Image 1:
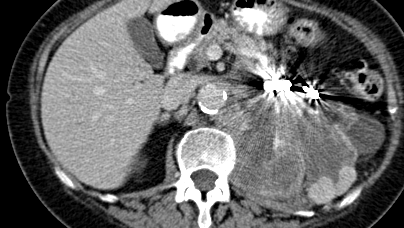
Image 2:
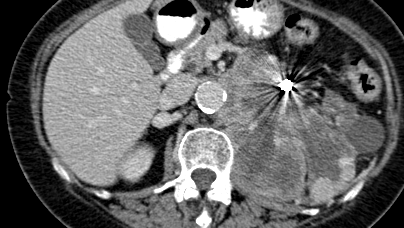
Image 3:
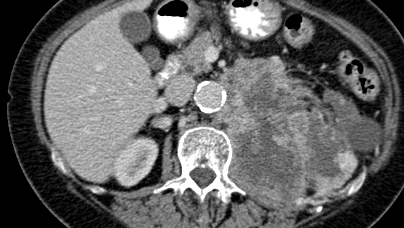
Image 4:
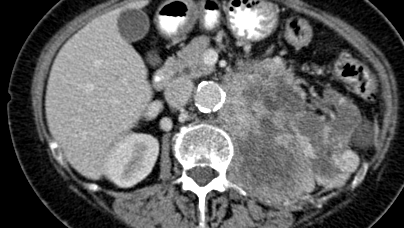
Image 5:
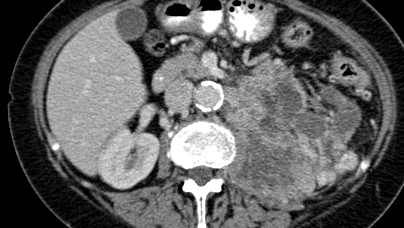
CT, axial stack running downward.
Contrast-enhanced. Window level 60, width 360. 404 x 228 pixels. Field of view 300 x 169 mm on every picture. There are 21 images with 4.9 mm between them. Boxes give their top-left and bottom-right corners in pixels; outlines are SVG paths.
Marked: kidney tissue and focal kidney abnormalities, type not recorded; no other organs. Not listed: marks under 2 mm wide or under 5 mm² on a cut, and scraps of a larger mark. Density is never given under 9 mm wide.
The right kidney comes into view on image 2. On image 5, right kidney x1=96 y1=126 x2=162 y2=192. No focal abnormality is marked on images 1 to 5.
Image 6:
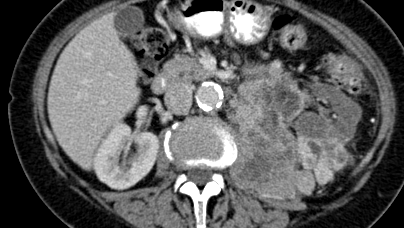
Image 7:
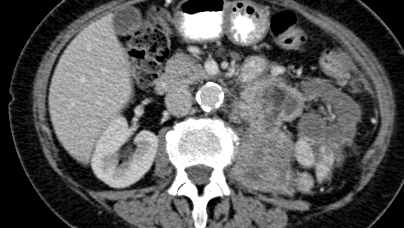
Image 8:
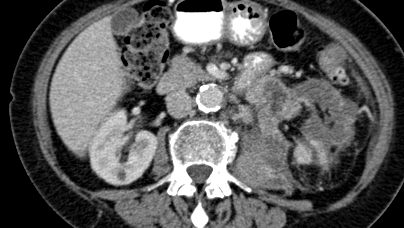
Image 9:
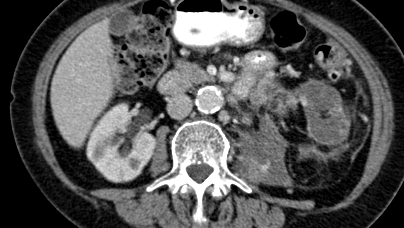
Image 7: right kidney x1=89 y1=114 x2=161 y2=191. The right kidney has a focal abnormality of 0.8 x 0.6 cm, posterior upper pole, seen on image 8, x1=116 y1=169 x2=127 y2=182. A further focal abnormality on the right goes on past image 9.
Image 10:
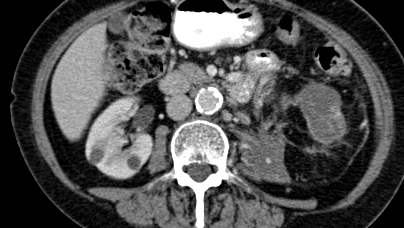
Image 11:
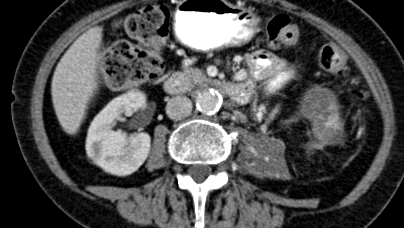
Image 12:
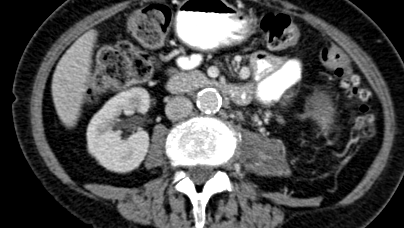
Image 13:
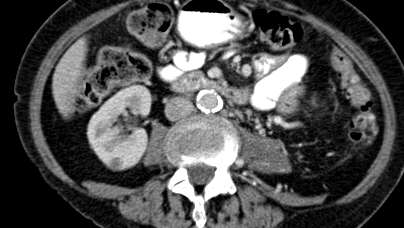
On image 13, right kidney outline M134 85L144 86L151 94L152 103L151 110L149 111L148 116H141L139 111H133L132 109L128 107L124 113H122L117 118L113 125L115 128L121 129V132L123 134H131L134 129L145 130V132L147 133V145L145 146L143 156L133 167L120 169V163L117 158H115L109 165H106L103 161L99 159L97 154L91 148L89 137L87 136V128L89 127L91 118L101 108L102 105L105 104V102L117 93H119L120 91Z. 1.3 x 1.0 cm focal abnormality of the right kidney, posteromedial part, at the junction of the interpolar region and upper pole, seen from image 9 to 10; on image 10 it is at x1=126 y1=154 x2=142 y2=172; mean about 5 HU, near water density, lower than the kidney tissue beside it (about 135 HU). The right kidney has a focal abnormality of 1.3 x 1.1 cm, posterolateral interpolar region, on images 9 to 11, widest on image 10 at x1=87 y1=147 x2=106 y2=165; mean about 25 HU, darker than the nearby kidney tissue (about 120 HU). Another focal abnormality on the right continues beyond image 13.
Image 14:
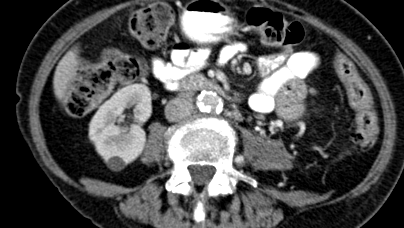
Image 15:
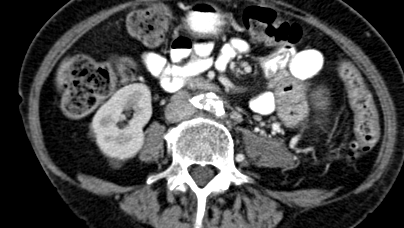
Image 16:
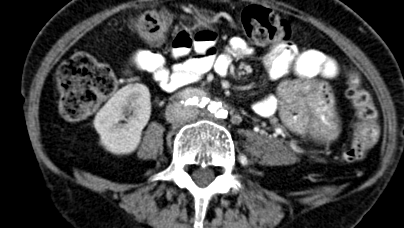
Image 16: right kidney x1=92 y1=81 x2=153 y2=155. The right kidney has a focal abnormality of 1.5 x 1.1 cm, posterior interpolar region, on images 13 to 15, widest on image 14 at x1=105 y1=155 x2=127 y2=172; about 15 HU inside, near water density, hypodense to the adjacent parenchyma (145 HU).
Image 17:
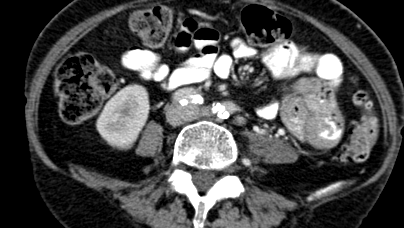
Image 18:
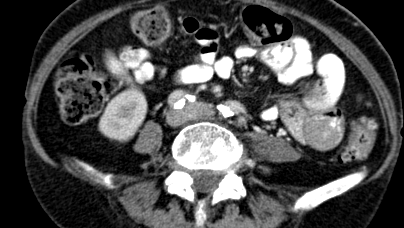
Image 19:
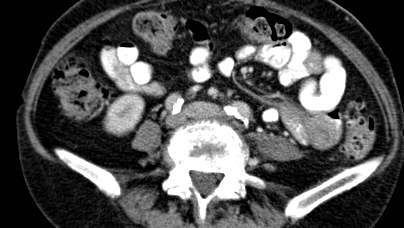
On image 18, right kidney x1=97 y1=87 x2=150 y2=143.
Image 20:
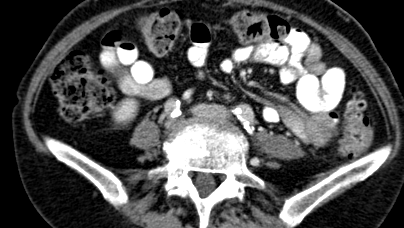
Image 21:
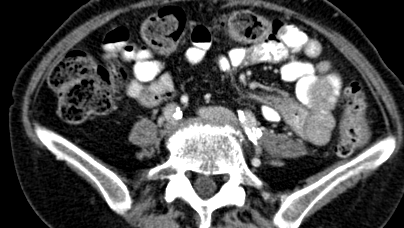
Images 20 to 21: no focal abnormality recorded. Right kidney: last seen on image 20.
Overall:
Right kidney: about 11 cm long, about 120 mL of kidney tissue, four marked focal abnormalities seen on these images.
The left renal fossa holds no kidney.